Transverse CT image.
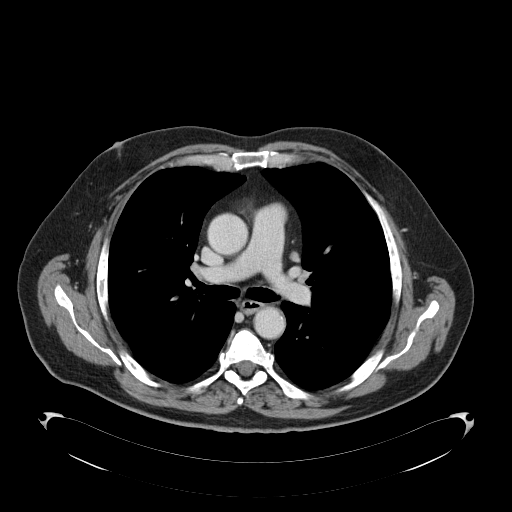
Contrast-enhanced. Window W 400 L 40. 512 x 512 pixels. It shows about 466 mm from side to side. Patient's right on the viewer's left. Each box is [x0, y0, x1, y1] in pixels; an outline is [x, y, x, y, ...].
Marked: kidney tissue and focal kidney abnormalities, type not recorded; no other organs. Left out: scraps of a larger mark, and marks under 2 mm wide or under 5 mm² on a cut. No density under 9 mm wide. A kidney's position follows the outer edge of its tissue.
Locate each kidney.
No kidney is on this slice, which lies roughly 20 cm above the level of the kidneys.
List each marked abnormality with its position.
None.